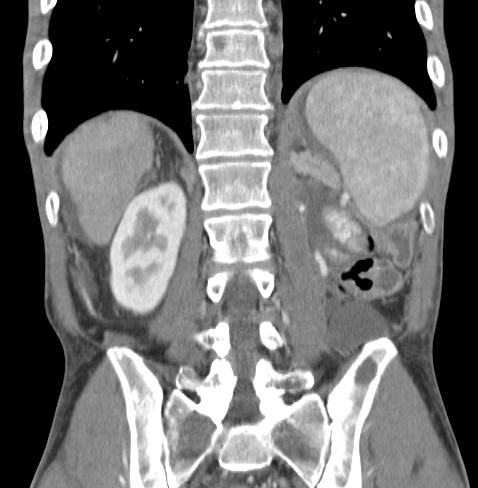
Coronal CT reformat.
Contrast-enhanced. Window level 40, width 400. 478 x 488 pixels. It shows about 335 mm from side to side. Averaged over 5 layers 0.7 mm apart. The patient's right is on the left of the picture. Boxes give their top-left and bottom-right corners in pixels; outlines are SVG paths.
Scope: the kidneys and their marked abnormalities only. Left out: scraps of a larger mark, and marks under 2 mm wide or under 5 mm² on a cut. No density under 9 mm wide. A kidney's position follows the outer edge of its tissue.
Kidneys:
Right kidney x1=108 y1=180 x2=188 y2=316. No left kidney on this image.
The right kidney shows no marked lesion here.